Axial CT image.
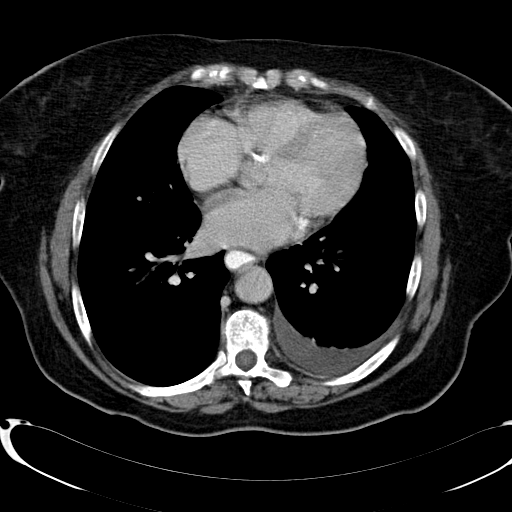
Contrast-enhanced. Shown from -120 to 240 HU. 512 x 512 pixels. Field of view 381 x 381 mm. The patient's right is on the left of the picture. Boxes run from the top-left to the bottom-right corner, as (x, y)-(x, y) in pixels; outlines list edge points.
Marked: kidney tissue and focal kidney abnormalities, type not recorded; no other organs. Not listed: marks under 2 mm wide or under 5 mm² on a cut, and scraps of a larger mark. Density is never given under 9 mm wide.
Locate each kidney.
This slice is about 9 cm above the level of the kidneys and shows no kidney.
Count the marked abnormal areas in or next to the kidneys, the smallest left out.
None.